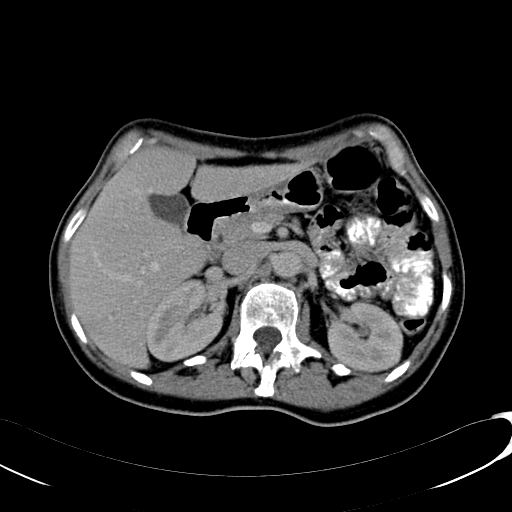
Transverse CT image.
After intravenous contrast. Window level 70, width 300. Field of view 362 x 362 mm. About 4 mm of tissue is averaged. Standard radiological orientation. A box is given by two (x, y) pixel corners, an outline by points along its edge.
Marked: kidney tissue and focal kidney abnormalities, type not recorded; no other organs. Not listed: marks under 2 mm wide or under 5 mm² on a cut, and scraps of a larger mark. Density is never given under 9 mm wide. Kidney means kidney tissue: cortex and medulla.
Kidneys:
Right kidney (145, 280)-(227, 364), at the level of its mid portion. The left renal parenchyma is at (326, 301)-(404, 373).
No focal abnormality is marked in either kidney on this image.